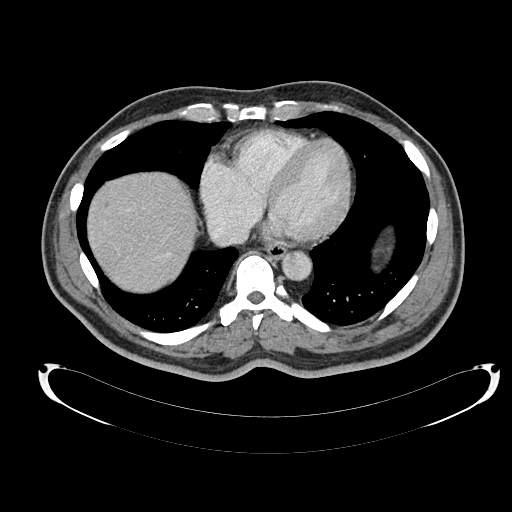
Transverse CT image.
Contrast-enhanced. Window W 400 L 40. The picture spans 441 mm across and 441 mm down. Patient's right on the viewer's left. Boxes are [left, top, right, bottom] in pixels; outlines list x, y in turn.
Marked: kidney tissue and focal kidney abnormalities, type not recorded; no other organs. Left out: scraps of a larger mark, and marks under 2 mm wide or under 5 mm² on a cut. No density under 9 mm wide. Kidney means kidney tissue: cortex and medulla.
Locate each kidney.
No kidney is on this slice, which lies roughly 7 cm above the level of the kidneys.
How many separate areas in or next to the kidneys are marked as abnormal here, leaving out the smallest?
None.